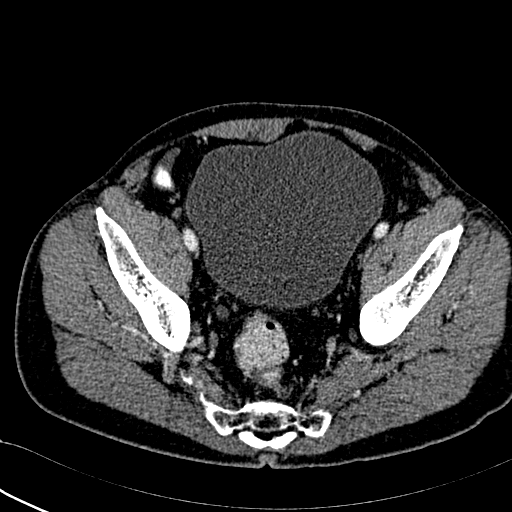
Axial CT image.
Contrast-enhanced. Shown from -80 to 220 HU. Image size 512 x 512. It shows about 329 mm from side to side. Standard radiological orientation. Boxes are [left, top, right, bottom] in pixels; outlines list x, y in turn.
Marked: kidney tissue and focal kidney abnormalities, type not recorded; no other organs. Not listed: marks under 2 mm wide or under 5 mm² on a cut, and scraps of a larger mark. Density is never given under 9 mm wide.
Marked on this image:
This slice is about 12 cm below the level of the kidney and shows no kidney.